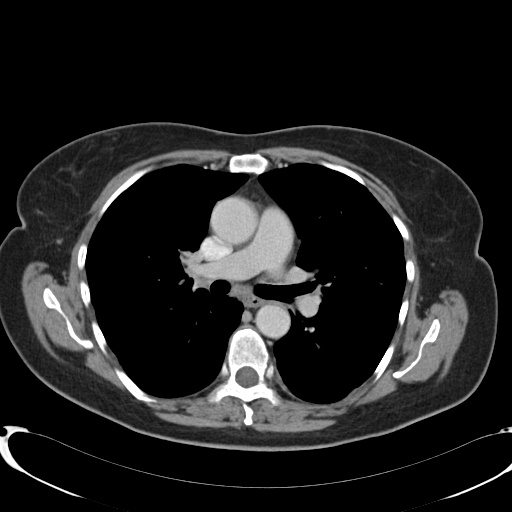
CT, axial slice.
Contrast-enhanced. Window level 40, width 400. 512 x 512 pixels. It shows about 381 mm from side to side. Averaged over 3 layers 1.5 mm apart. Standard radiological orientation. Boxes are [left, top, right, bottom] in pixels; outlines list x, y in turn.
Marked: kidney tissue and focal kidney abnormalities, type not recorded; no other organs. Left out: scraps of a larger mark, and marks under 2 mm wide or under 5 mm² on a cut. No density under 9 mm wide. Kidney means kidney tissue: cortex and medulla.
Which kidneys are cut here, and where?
This slice is roughly 15 cm above the level of the kidneys and shows no kidney.
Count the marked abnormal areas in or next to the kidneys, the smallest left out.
None.